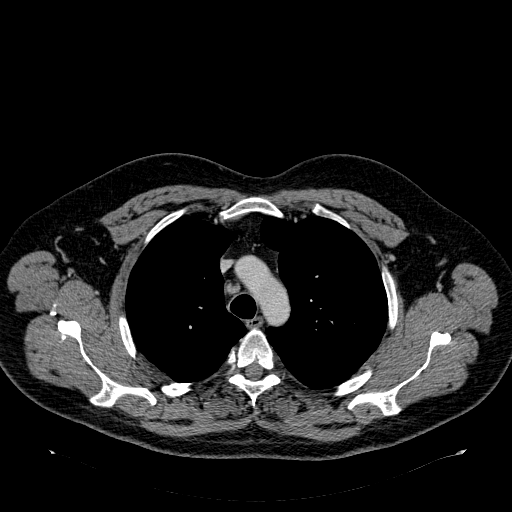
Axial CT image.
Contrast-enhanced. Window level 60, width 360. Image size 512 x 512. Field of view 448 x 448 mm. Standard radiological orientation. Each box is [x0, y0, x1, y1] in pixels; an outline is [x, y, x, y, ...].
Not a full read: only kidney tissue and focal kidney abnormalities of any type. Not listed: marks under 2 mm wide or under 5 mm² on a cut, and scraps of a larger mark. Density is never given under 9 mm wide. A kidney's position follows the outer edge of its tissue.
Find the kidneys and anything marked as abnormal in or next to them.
No kidney is on this slice, which lies about 22 cm above the level of the kidneys.